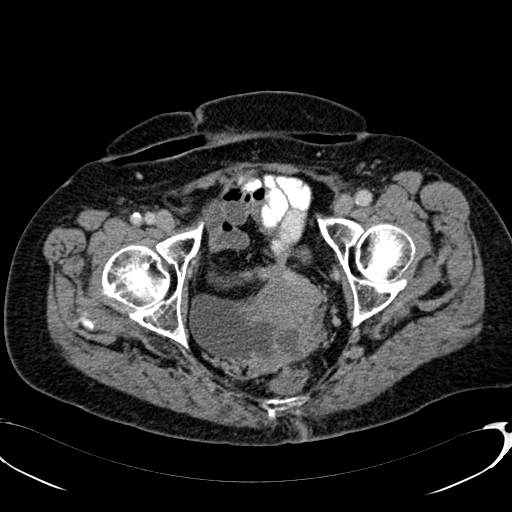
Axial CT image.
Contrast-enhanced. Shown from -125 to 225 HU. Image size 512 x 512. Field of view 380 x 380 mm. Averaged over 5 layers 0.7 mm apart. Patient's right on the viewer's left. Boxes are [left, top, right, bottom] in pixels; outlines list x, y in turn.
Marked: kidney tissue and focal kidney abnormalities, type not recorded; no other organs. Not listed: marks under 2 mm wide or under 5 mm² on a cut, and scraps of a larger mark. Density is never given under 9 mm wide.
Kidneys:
This slice is roughly 12 cm below the level of the kidneys and shows no kidney.